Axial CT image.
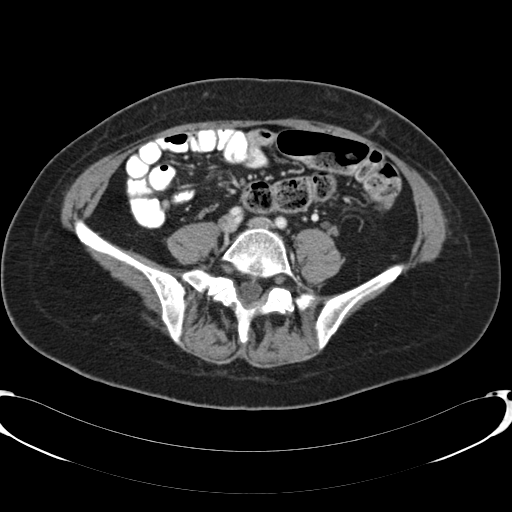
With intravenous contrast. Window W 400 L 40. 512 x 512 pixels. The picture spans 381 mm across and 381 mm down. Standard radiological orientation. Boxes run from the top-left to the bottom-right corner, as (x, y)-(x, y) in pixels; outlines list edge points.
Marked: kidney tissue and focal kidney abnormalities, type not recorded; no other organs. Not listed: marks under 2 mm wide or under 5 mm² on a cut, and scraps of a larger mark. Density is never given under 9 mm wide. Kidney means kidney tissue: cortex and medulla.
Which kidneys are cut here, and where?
This slice is roughly 4 cm below the level of the kidneys and shows no kidney.
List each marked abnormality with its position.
None.